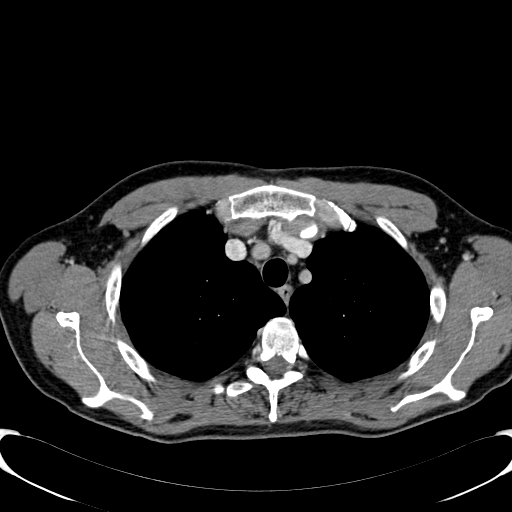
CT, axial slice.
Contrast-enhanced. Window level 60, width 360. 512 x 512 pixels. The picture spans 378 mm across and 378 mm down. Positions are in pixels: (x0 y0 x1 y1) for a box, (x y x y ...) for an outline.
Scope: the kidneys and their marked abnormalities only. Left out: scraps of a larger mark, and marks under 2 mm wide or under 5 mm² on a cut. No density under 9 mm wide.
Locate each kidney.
No kidney is on this slice, which lies roughly 24 cm above the level of the kidney.
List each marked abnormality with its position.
None.